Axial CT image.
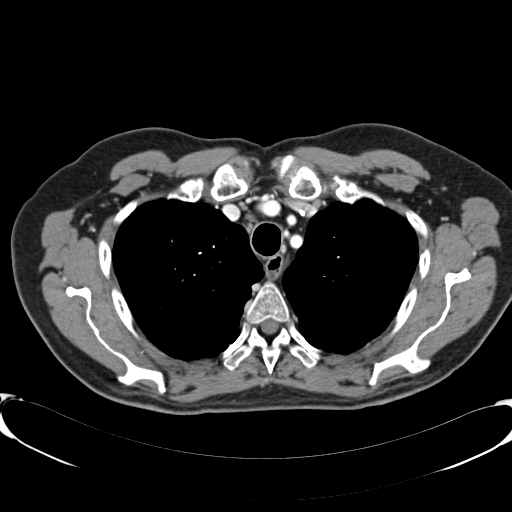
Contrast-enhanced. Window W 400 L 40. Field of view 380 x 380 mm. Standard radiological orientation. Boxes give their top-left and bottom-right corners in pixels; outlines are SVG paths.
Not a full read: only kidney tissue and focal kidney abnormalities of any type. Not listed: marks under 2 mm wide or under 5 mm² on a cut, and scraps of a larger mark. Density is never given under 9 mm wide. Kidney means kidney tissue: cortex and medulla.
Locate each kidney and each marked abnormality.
This slice is roughly 25 cm above the level of the kidneys and shows no kidney.